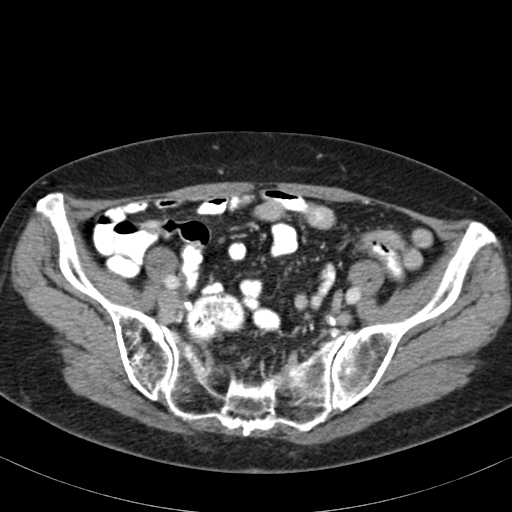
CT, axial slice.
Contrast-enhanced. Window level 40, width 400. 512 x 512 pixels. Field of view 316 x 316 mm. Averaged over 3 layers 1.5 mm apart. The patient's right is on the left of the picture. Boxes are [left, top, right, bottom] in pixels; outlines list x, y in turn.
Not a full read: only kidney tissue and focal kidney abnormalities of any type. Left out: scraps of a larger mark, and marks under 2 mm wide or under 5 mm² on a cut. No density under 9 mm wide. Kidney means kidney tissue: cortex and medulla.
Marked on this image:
This slice is about 10 cm below the level of the kidneys and shows no kidney.